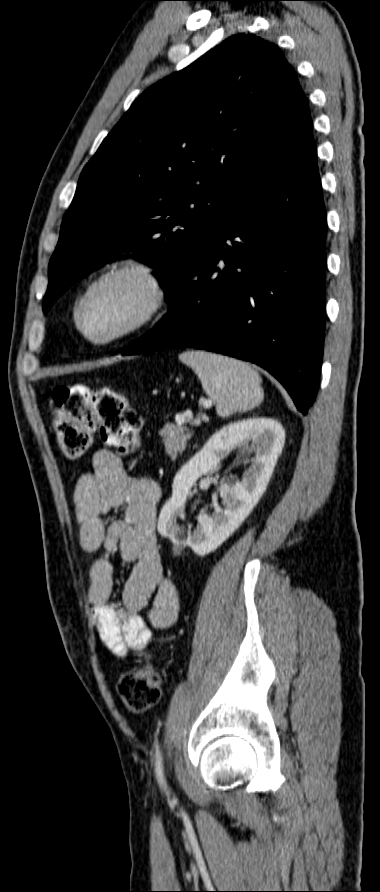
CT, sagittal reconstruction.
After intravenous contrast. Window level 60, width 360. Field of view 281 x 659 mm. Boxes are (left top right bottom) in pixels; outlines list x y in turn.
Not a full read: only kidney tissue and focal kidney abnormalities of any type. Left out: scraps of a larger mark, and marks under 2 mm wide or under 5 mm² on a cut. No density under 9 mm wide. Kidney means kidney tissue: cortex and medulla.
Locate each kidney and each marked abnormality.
Left kidney (156 416 287 559).
Lesion of the left kidney, 9 x 7 mm, at (171 546 184 558).
Left renal lesion, at (176 527 187 541); only its edge is cut here.